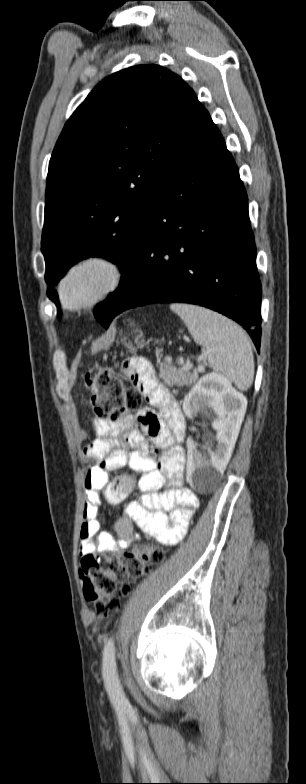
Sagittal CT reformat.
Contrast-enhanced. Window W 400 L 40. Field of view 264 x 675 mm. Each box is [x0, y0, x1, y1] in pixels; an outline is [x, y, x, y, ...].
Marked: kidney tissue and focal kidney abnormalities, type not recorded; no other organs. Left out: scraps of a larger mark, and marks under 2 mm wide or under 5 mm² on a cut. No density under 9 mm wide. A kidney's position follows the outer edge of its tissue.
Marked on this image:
Left kidney tissue: outline [210, 372, 226, 376, 227, 380, 231, 383, 232, 387, 242, 392, 246, 396, 246, 417, 244, 423, 241, 426, 240, 434, 235, 444, 232, 458, 228, 463, 223, 475, 219, 474, 213, 467, 204, 467, 192, 475, 192, 481, 194, 488, 192, 489, 186, 477, 188, 437, 192, 437, 197, 441, 199, 448, 204, 453, 217, 444, 216, 432, 213, 429, 214, 416, 209, 410, 198, 413, 196, 416, 189, 418, 183, 411, 182, 402, 184, 396, 197, 382, 198, 379, 204, 374].
27 mm focal abnormality of the left kidney, lower third, at [191, 466, 224, 497]; attenuation near 10 HU, near water density.